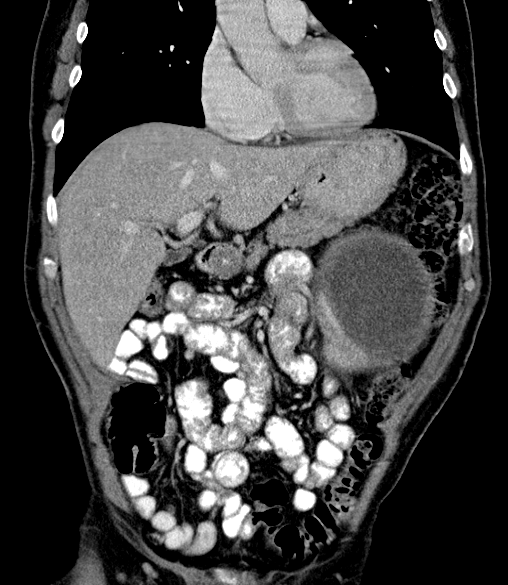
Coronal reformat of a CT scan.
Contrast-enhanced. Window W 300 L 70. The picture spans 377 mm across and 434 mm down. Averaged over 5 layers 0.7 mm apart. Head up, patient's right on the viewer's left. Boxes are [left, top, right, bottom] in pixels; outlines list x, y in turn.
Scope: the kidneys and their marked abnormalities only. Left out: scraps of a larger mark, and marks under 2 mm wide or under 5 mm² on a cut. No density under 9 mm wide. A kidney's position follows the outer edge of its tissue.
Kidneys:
The right kidney is not seen on this cut. Left kidney tissue: outline [318, 280, 320, 293, 324, 301, 335, 312, 336, 323, 345, 334, 348, 342, 367, 358, 377, 364, 386, 365, 388, 368, 387, 369, 380, 371, 349, 370, 329, 355, 326, 348, 322, 327, 312, 306].
The left kidney has a lesion of 102 by 81 mm, outline [352, 235, 389, 235, 396, 237, 409, 247, 420, 258, 432, 280, 433, 287, 435, 290, 428, 311, 427, 335, 406, 359, 394, 366, 376, 364, 363, 356, 349, 344, 345, 335, 336, 324, 334, 312, 326, 305, 319, 292, 319, 257, 334, 243, 345, 237]; mean about 20 HU, lower than the kidney tissue beside it (about 80 HU).